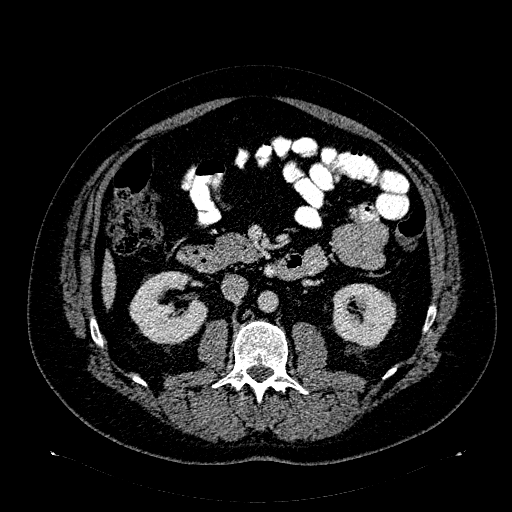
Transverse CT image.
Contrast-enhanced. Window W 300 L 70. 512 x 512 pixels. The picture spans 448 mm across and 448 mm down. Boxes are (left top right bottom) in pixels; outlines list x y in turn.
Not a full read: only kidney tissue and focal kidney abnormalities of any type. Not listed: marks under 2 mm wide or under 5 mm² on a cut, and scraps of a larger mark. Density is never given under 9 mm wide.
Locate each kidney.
Right kidney tissue: (127 270 209 345), at the level of its mid portion. The left renal parenchyma is at (332 282 397 347), at the level of its lower pole.
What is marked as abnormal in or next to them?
No focal abnormality is marked in either kidney on this image.